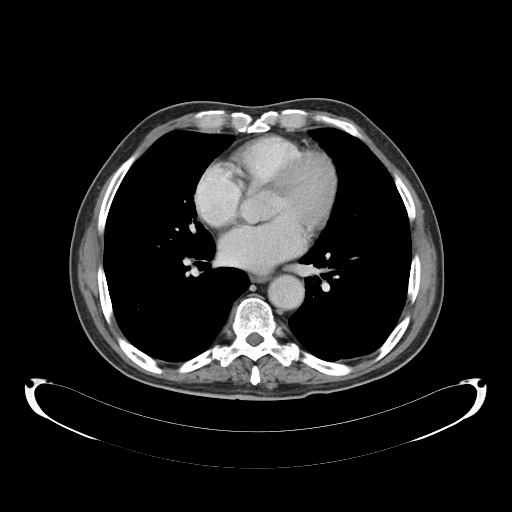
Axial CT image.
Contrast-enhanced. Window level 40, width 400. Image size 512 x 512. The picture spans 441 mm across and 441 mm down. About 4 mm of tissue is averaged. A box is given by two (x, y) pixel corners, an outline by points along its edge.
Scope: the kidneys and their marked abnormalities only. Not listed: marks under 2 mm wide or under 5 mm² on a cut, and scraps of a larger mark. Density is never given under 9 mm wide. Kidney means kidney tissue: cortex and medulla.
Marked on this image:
The slice lies above the level of the kidneys, by roughly 10 cm; no kidney tissue is cut.